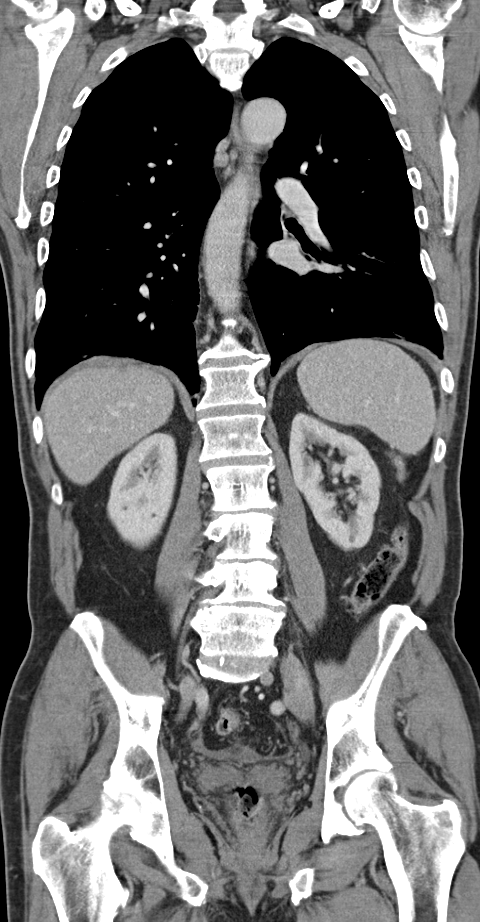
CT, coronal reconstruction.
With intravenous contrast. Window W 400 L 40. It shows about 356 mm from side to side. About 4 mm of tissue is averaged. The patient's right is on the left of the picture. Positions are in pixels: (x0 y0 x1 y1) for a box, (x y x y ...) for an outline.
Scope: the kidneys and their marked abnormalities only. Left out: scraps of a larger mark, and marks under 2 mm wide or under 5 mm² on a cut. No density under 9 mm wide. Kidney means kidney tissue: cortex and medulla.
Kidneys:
Right kidney tissue: outline (153 433 167 434 175 439 177 463 175 472 174 494 169 509 169 517 159 529 156 536 147 544 133 545 127 542 122 533 108 516 107 506 111 495 111 489 114 483 114 477 123 458 131 449 137 446). Left kidney tissue: outline (300 412 306 413 314 419 355 438 368 452 377 466 378 472 381 477 381 498 373 520 372 535 368 543 361 548 344 550 335 541 329 538 327 533 315 518 311 508 307 504 293 479 289 451 290 432 294 416).
| Finding and side | Description | Size on this cut | Attenuation | Position |
|---|---|---|---|---|
| abnormality, right kidney | under 5 mm on this cut | - | - | (123 505 128 511) |
The left kidney shows no marked abnormality here.